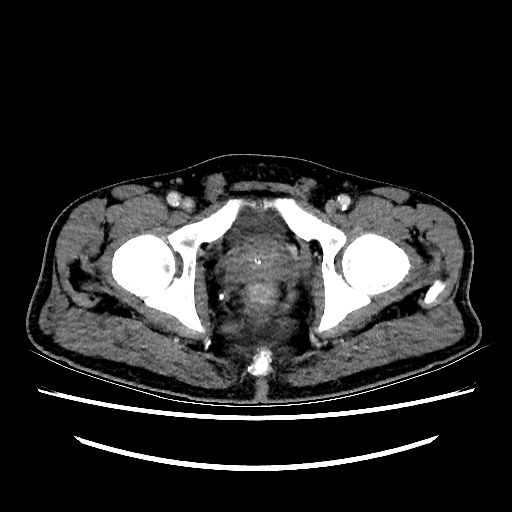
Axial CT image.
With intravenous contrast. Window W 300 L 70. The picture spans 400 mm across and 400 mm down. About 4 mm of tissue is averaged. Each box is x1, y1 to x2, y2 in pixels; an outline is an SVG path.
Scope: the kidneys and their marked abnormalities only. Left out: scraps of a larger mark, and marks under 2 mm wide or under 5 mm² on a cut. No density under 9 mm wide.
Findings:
No kidney is on this slice, which lies about 18 cm below the level of the kidneys.